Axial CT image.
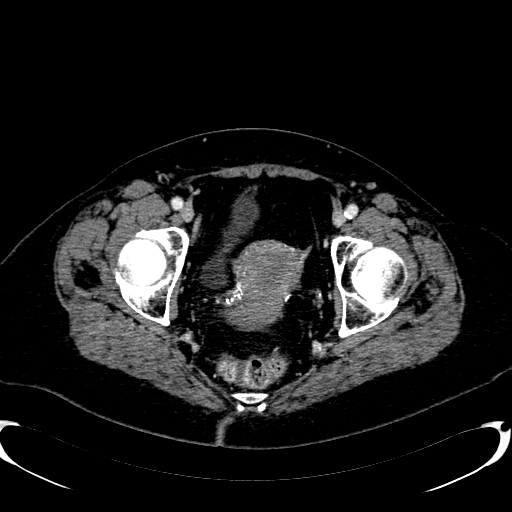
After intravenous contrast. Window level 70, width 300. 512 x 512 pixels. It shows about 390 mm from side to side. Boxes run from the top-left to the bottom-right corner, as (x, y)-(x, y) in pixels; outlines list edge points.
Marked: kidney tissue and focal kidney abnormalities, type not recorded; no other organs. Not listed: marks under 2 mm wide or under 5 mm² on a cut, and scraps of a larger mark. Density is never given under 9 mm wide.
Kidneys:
The slice lies below the level of the kidney, by about 15 cm; no kidney tissue is cut.